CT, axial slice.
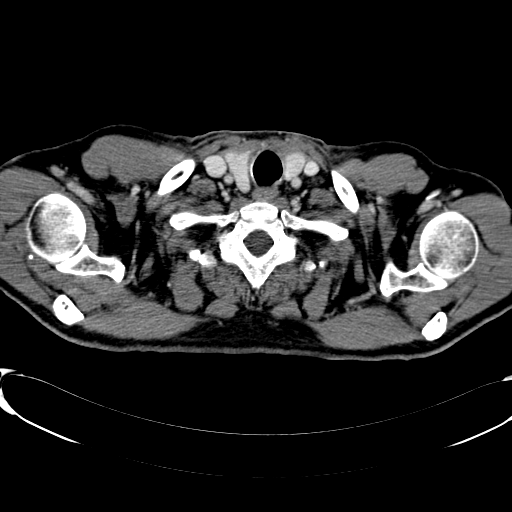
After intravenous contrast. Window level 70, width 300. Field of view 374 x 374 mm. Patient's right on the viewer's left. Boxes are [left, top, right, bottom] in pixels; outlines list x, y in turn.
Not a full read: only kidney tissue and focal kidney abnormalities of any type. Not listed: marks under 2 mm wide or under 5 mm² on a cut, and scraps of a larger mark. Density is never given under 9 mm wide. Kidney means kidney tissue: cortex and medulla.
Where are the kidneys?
This slice is roughly 27 cm above the level of the kidneys and shows no kidney.
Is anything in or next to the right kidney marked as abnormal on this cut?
No.
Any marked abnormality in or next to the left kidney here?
No.